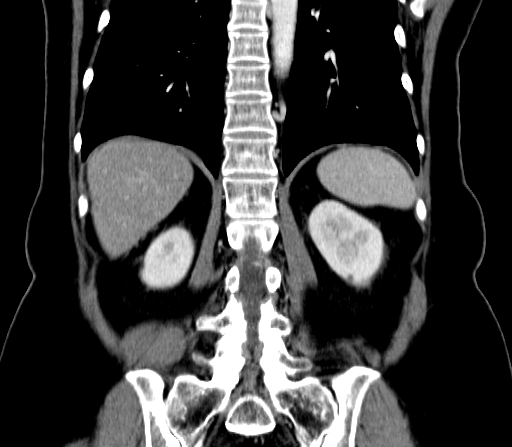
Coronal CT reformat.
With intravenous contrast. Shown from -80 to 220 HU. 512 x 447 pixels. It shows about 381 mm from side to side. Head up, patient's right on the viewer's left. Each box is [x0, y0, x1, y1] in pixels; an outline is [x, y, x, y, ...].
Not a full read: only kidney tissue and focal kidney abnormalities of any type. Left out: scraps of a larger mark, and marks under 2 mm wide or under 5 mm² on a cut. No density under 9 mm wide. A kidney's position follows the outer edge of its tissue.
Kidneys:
Right kidney [140, 224, 195, 289]. Left kidney tissue: [307, 198, 385, 287].
| Finding | Site and notes | Size | Density | Location |
|---|---|---|---|---|
| focal lesion, left kidney | - | 5 x 4 mm | - | [346, 274, 354, 283] |
The right kidney shows no marked focal lesion here.